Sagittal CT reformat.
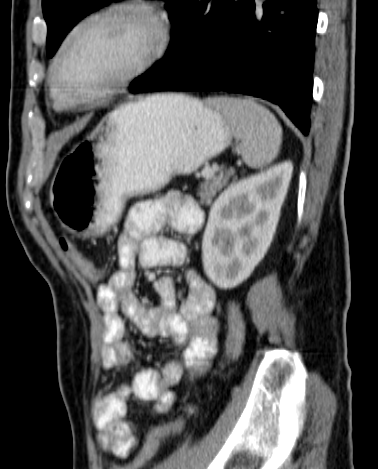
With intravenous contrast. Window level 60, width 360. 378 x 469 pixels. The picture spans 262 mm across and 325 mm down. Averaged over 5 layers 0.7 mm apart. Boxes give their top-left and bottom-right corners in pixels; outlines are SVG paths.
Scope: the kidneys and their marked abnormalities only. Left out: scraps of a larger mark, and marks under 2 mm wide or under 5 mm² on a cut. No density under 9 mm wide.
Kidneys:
Left kidney tissue: x1=199 y1=160 x2=294 y2=291.
The left kidney shows no marked focal abnormality here.